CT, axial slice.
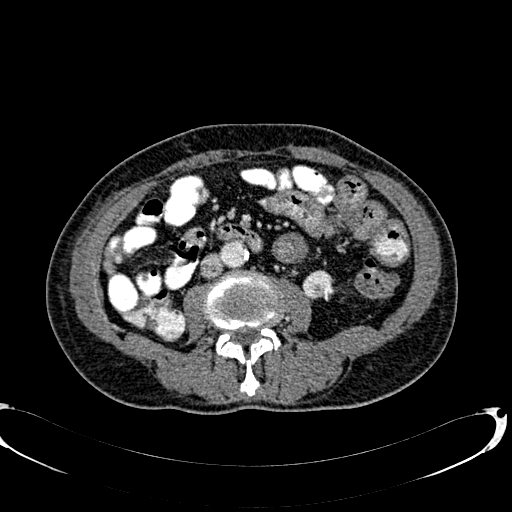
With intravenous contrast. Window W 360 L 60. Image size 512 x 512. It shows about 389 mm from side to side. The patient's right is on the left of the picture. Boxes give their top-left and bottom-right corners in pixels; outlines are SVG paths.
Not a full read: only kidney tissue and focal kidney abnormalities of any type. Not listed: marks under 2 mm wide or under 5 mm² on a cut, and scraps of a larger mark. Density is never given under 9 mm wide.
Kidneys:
No right kidney on this image. Left kidney tissue: outline M315 271H325L332 278L333 292L329 296L325 297L324 296L311 297L307 294H305L304 291L305 279L312 272Z, at the level of its lower pole.
No focal abnormality is marked in the left kidney on this image.